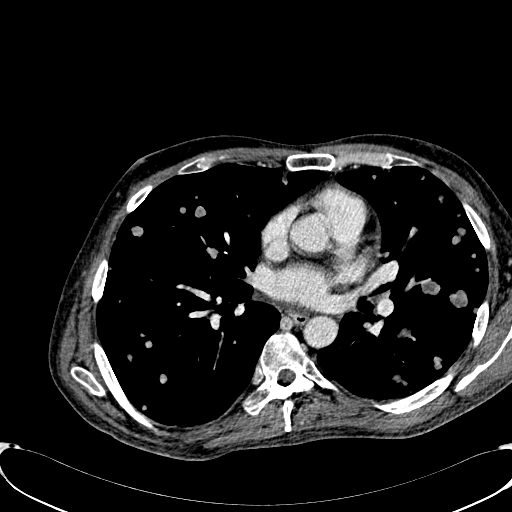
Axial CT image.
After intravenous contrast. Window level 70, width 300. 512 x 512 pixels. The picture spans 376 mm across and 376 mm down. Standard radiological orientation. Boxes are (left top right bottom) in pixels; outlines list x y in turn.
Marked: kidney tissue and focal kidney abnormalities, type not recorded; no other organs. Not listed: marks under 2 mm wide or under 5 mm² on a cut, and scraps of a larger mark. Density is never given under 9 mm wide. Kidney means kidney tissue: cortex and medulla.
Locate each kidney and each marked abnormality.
This slice is roughly 14 cm above the level of the kidneys and shows no kidney.